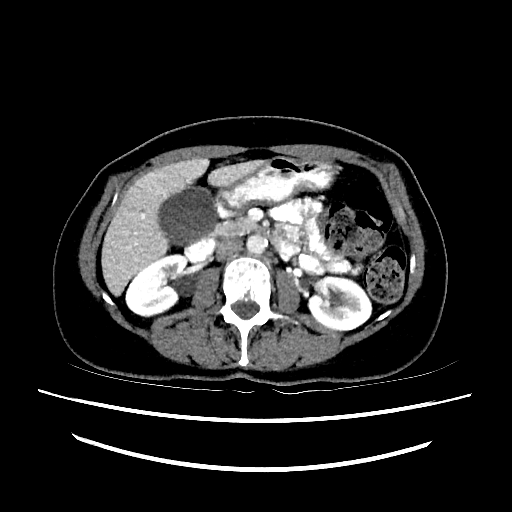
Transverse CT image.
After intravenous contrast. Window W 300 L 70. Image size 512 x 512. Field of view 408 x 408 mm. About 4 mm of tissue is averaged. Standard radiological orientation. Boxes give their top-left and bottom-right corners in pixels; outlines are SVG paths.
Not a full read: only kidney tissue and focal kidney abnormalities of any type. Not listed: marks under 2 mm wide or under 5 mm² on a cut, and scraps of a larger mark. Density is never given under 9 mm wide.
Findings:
Right kidney tissue: outline M169 255H182L188 258V263L183 270V275L177 280H170L167 284L178 292L177 303L166 311L152 317H146L141 314L133 312L126 304V292L134 278L148 266L157 261H160L162 257H166Z. Left kidney tissue: outline M328 277L350 280L358 285L364 291L371 303L372 313L364 322L360 324L362 325H358L355 329L351 330L331 329L314 315L310 308V299L314 295L325 300H330L331 305L334 307H339L342 304L341 298L336 295L333 291L330 289L328 290L322 285V280Z.
No focal abnormality is recorded in either kidney on this cut.